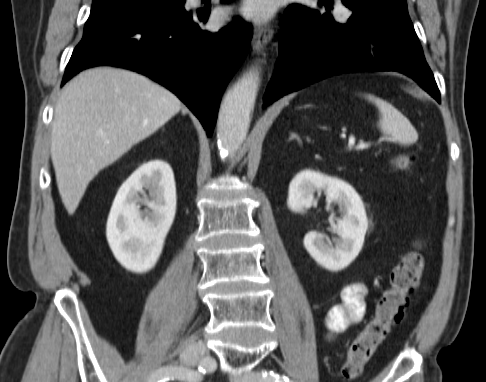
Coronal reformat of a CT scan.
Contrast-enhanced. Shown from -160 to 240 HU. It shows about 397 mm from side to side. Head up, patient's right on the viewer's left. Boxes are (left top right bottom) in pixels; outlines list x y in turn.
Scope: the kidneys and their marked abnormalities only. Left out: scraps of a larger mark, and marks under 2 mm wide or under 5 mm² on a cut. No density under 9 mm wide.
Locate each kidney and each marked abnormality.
Right kidney (104 156 179 275). Left kidney (286 167 370 274).
No abnormality is recorded in either kidney on this cut.